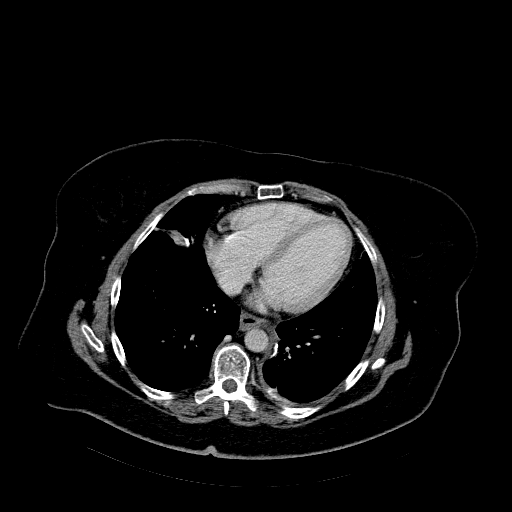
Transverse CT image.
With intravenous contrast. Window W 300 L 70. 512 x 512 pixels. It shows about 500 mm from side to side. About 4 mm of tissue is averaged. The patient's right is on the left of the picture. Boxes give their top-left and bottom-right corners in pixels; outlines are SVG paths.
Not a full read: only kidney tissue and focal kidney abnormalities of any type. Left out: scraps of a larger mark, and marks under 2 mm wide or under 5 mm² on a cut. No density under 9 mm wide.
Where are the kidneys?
No kidney is on this slice, which lies roughly 10 cm above the level of the kidneys.
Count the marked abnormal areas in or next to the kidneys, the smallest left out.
None.